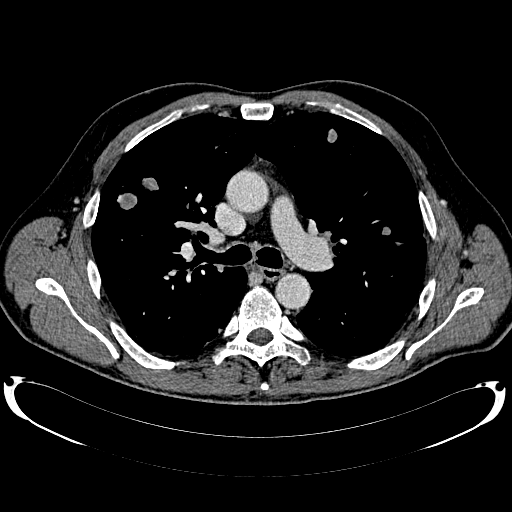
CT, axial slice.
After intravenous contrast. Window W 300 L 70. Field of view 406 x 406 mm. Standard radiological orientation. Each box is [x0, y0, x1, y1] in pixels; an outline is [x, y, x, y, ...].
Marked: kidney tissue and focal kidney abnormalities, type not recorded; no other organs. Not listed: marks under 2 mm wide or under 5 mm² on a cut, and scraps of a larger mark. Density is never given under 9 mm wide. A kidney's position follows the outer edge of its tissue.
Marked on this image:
This slice is about 18 cm above the level of the kidneys and shows no kidney.